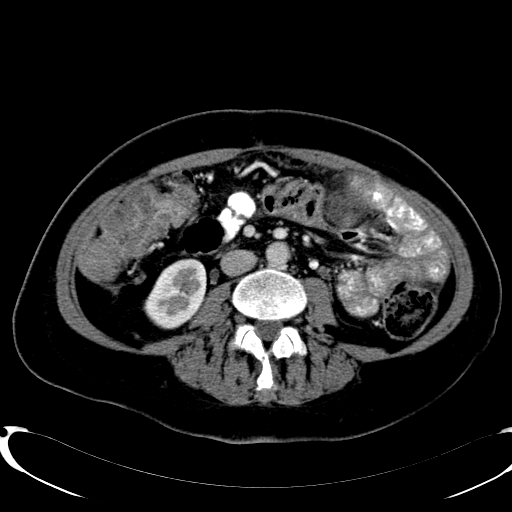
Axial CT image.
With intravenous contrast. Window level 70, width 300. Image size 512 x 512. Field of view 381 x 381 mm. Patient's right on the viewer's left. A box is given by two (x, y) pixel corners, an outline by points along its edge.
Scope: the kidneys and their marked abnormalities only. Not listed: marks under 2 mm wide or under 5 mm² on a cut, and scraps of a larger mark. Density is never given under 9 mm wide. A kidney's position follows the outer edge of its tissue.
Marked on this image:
The right renal parenchyma is at (143, 257)-(209, 331), at the level of its lower third. The left kidney is not seen on this cut.
The right kidney shows no marked focal lesion here.